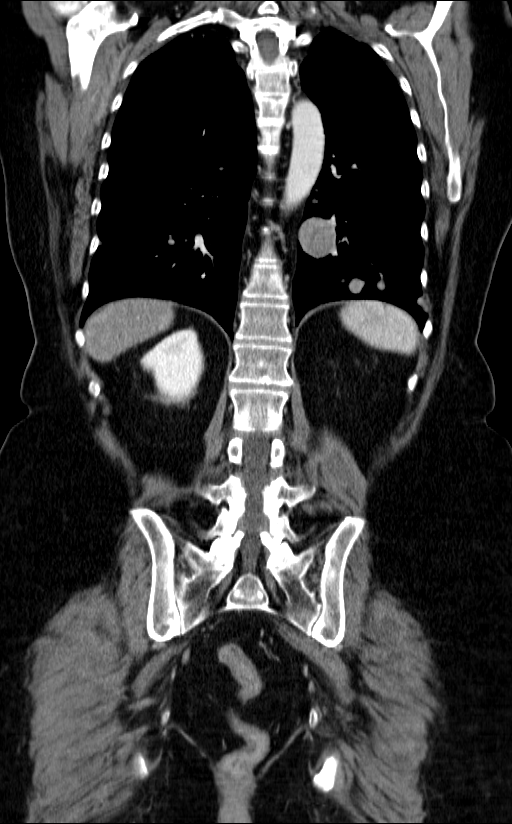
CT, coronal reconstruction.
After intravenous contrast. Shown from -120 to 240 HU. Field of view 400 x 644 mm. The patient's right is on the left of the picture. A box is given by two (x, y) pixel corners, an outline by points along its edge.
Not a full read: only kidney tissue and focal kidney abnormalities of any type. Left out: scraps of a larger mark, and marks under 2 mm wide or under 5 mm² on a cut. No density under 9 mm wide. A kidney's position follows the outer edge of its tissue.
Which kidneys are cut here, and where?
Right kidney (141, 328)-(204, 405). No left kidney on this image.
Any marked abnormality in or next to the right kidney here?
No. No abnormality is recorded in the right kidney on this cut.
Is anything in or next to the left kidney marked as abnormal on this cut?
No.